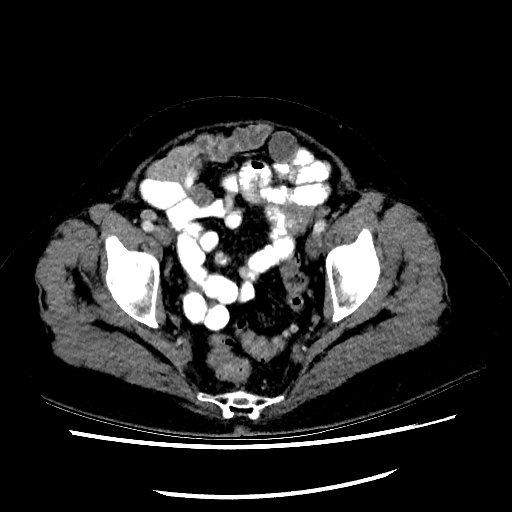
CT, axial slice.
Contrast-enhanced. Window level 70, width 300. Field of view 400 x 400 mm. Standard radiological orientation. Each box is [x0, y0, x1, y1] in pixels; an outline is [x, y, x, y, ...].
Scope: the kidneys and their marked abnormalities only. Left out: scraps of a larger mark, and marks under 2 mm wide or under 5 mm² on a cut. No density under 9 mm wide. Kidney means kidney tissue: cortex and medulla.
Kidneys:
No kidney is on this slice, which lies about 11 cm below the level of the kidneys.